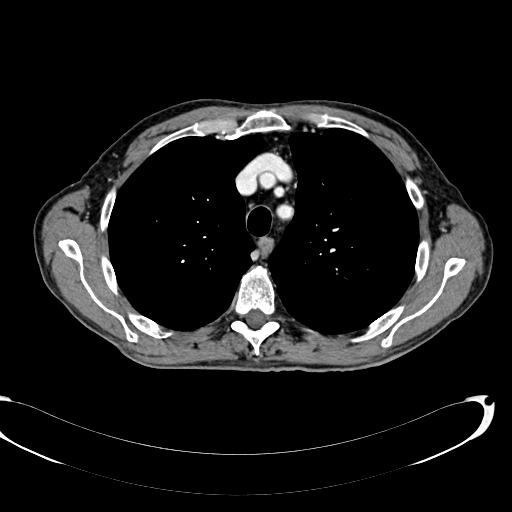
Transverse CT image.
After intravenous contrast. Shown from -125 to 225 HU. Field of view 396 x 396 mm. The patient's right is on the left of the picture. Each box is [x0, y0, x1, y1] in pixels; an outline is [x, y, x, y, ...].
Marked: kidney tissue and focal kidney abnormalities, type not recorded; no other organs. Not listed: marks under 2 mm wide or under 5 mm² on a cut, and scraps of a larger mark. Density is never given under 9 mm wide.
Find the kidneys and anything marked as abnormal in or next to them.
No kidney is on this slice, which lies roughly 19 cm above the level of the kidney.